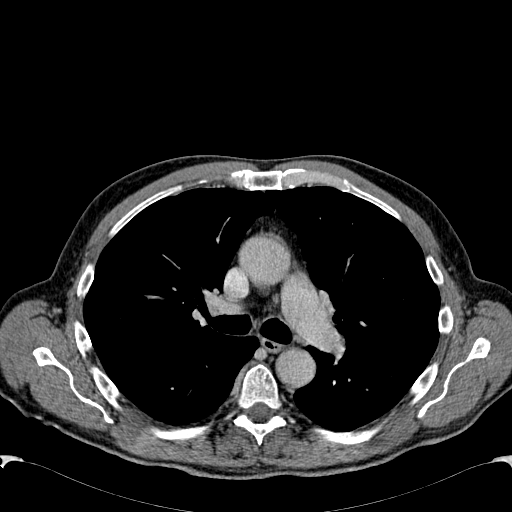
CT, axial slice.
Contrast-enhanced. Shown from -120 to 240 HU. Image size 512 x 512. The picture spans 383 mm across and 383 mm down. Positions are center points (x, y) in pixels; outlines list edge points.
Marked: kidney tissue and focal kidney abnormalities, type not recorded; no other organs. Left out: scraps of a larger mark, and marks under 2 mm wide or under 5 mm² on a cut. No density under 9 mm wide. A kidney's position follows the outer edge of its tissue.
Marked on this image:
The slice lies above the level of the kidneys, by about 15 cm; no kidney tissue is cut.